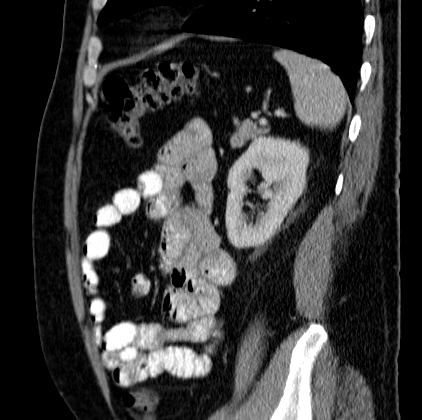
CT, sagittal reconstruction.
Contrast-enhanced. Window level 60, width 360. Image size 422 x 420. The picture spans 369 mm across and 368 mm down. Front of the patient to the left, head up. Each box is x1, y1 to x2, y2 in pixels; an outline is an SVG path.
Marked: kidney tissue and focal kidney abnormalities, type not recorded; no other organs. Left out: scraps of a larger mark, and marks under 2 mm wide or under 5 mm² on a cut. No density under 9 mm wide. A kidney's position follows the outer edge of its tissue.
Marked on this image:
The left renal parenchyma is at x1=224 y1=136 x2=311 y2=250.
The left kidney shows no marked lesion here.